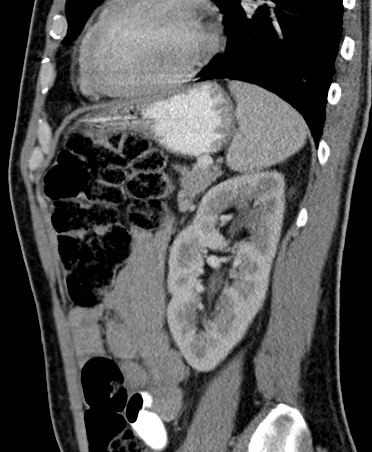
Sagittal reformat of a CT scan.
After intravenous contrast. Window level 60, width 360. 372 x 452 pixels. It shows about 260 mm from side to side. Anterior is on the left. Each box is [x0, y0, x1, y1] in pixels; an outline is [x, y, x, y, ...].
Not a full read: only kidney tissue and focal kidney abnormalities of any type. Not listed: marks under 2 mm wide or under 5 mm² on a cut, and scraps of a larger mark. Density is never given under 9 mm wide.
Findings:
Left kidney tissue: [165, 168, 287, 374].
No lesion is recorded in the left kidney on this cut.